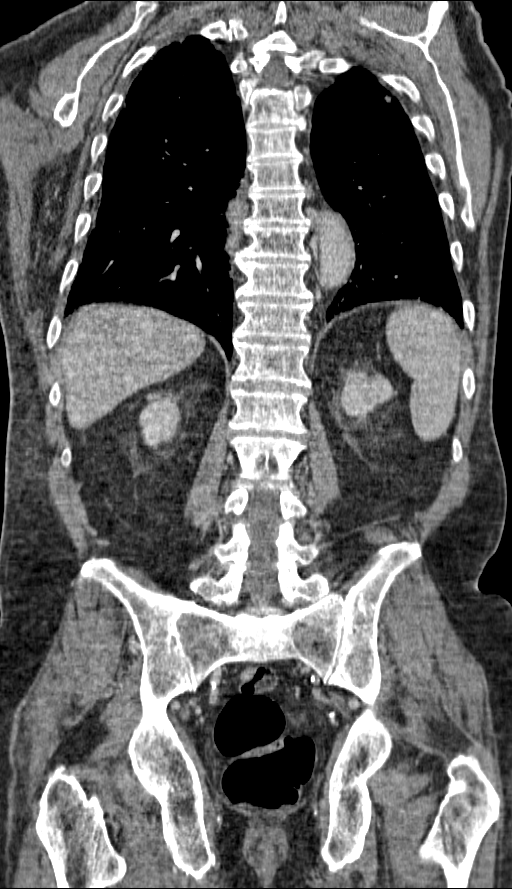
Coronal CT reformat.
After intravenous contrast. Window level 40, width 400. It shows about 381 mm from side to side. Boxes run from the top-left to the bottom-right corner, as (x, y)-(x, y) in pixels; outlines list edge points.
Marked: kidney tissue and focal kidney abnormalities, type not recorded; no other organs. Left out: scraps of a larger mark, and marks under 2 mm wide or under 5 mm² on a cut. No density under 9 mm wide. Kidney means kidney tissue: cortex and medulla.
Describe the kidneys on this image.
The right renal parenchyma is at (137, 391)-(183, 449). The left renal parenchyma is at (339, 369)-(395, 417).
No lesion is recorded in either kidney on this cut.